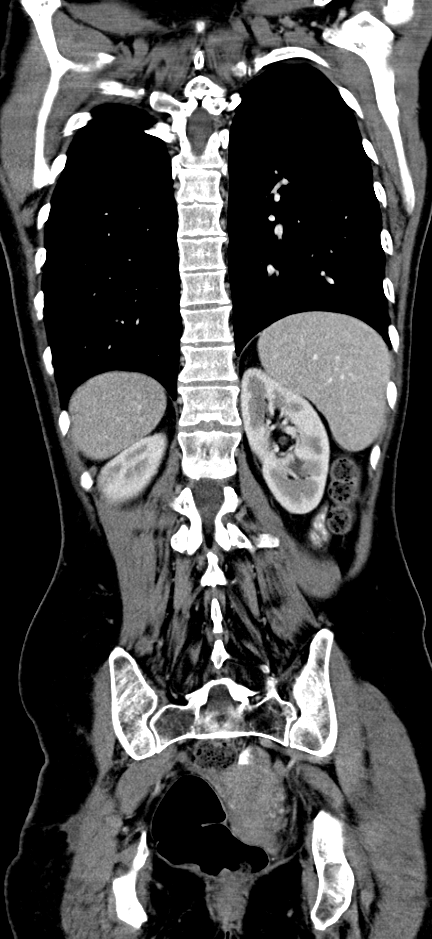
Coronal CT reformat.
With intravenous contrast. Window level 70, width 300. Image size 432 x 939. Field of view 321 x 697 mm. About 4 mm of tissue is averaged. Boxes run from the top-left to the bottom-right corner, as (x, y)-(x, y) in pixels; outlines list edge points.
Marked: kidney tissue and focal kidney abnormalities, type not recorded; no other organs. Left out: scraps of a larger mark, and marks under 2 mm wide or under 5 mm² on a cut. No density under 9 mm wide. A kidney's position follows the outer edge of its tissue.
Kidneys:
Right kidney tissue: outline (156, 434) (161, 434) (164, 436) (165, 449) (156, 472) (148, 485) (137, 496) (126, 500) (113, 500) (106, 496) (103, 488) (99, 483) (98, 477) (104, 466) (115, 456) (136, 441) (141, 438). Left kidney tissue: outline (251, 368) (257, 368) (263, 371) (269, 378) (278, 382) (280, 385) (306, 400) (319, 416) (326, 430) (330, 446) (329, 469) (322, 499) (316, 508) (311, 512) (305, 514) (291, 513) (277, 501) (265, 481) (262, 464) (253, 452) (249, 444) (249, 440) (243, 425) (241, 409) (241, 383) (244, 373).
No focal abnormality is recorded in either kidney on this cut.